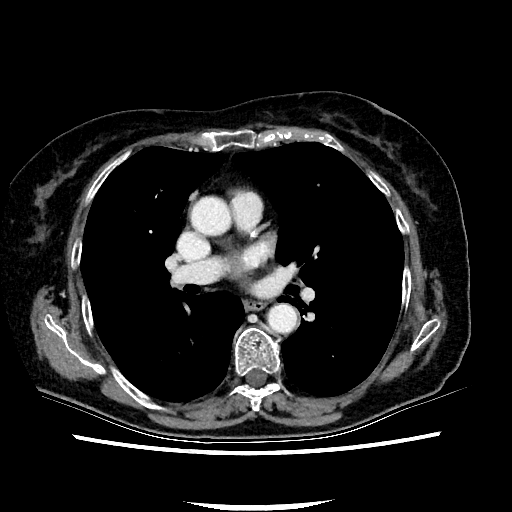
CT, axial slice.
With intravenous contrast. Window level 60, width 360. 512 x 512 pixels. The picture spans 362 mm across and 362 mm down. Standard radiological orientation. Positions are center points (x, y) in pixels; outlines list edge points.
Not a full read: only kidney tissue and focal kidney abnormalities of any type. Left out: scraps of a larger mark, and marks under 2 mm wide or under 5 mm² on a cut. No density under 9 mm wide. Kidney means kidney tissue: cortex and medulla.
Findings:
The slice lies above the level of the kidneys, by about 14 cm; no kidney tissue is cut.